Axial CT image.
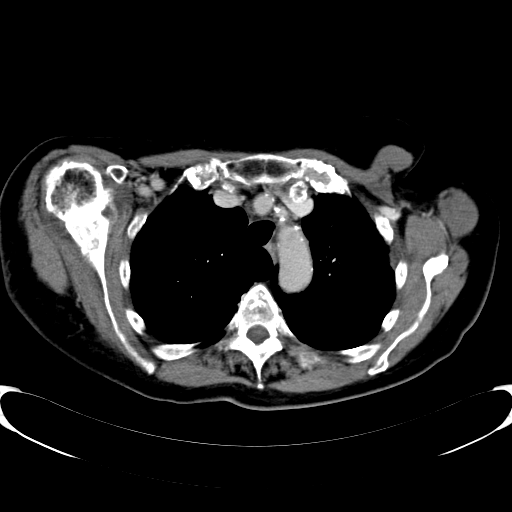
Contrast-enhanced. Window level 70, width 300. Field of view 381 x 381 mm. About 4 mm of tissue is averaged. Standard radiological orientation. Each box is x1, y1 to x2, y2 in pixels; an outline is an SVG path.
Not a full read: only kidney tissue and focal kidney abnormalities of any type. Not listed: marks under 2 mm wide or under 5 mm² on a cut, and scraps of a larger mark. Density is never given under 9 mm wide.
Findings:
This slice is about 15 cm above the level of the kidneys and shows no kidney.